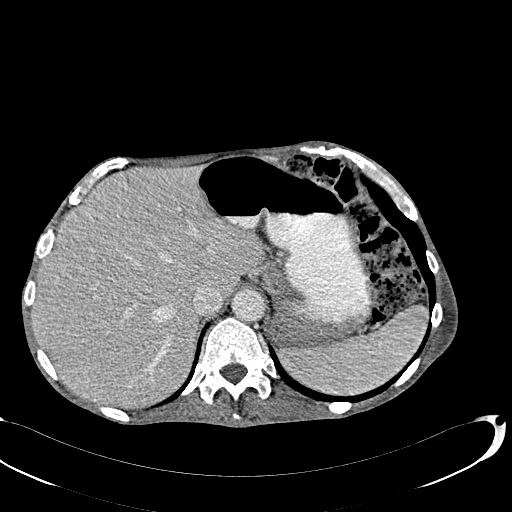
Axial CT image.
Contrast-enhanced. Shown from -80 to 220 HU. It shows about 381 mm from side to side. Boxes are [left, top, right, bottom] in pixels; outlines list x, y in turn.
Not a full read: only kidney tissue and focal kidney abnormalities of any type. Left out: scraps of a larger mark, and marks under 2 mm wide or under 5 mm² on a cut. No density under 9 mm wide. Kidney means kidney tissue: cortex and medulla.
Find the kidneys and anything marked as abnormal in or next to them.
The slice lies above the level of the kidney, by roughly 6 cm; no kidney tissue is cut.